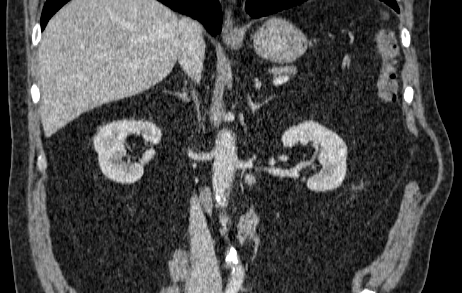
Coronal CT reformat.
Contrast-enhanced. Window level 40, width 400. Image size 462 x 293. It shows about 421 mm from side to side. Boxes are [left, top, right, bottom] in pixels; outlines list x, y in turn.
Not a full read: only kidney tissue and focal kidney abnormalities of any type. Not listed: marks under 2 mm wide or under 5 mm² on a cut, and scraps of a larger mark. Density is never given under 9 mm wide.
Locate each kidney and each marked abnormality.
Right kidney tissue: outline [115, 120, 148, 120, 156, 124, 161, 130, 162, 135, 160, 136, 161, 140, 159, 145, 153, 145, 151, 142, 144, 140, 141, 135, 135, 132, 132, 132, 131, 135, 128, 135, 125, 140, 123, 145, 126, 150, 126, 158, 124, 158, 123, 160, 126, 163, 131, 164, 140, 162, 143, 160, 143, 154, 145, 152, 148, 150, 155, 150, 155, 155, 149, 160, 145, 161, 142, 176, 136, 183, 118, 183, 107, 178, 101, 170, 99, 156, 94, 148, 94, 136, 100, 132, 106, 124, 113, 122]. Left kidney tissue: outline [313, 121, 318, 122, 338, 135, 340, 135, 347, 145, 347, 175, 337, 188, 330, 191, 324, 191, 321, 193, 312, 191, 307, 186, 311, 176, 316, 175, 321, 170, 322, 166, 318, 157, 320, 156, 319, 154, 325, 150, 324, 146, 320, 143, 296, 142, 290, 147, 285, 147, 282, 137, 294, 125, 300, 124, 302, 122].
No focal lesion is recorded in either kidney on this cut.